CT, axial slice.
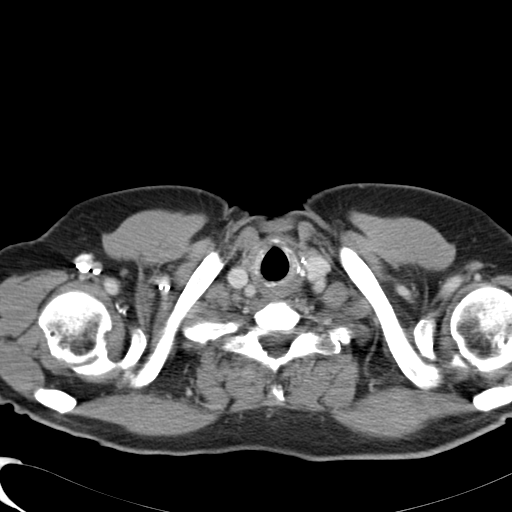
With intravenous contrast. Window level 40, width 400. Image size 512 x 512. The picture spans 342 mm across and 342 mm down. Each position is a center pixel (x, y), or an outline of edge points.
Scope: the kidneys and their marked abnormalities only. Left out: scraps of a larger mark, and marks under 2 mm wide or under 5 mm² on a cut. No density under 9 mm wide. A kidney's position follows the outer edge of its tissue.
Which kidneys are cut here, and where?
The slice lies above the level of the kidneys, by about 28 cm; no kidney tissue is cut.
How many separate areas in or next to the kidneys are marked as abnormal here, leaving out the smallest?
None.